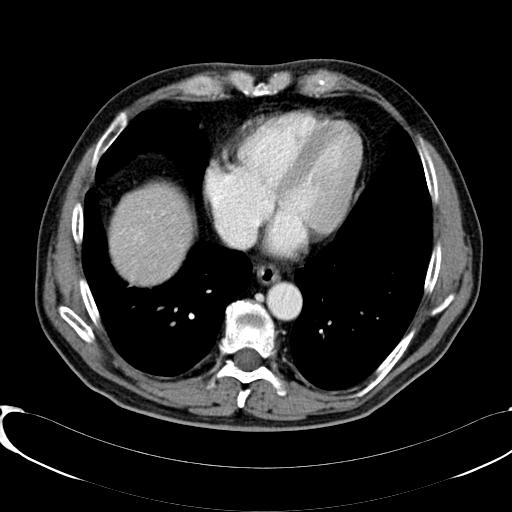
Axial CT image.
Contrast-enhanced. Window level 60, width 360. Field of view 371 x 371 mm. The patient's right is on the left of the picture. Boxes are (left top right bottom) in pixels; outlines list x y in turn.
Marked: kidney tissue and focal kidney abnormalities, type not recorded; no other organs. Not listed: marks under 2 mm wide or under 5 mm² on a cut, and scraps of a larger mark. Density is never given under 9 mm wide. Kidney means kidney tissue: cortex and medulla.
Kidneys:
The slice lies above the level of the kidneys, by roughly 9 cm; no kidney tissue is cut.